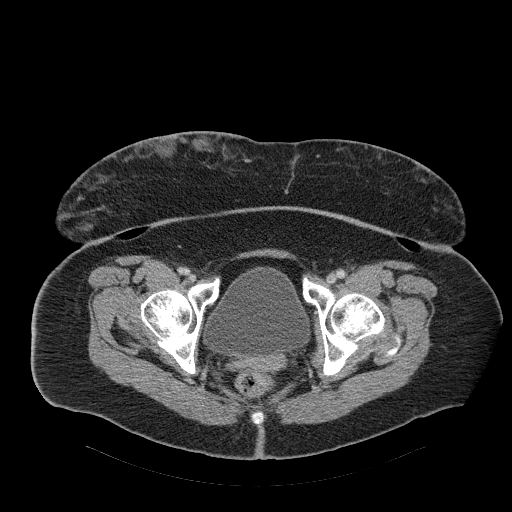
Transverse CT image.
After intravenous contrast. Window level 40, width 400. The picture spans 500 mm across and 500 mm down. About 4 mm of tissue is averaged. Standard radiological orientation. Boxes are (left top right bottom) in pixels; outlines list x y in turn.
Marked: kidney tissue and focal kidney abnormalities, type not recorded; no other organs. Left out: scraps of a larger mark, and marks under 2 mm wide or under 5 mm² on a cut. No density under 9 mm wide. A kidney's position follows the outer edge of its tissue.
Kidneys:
This slice is about 21 cm below the level of the kidneys and shows no kidney.